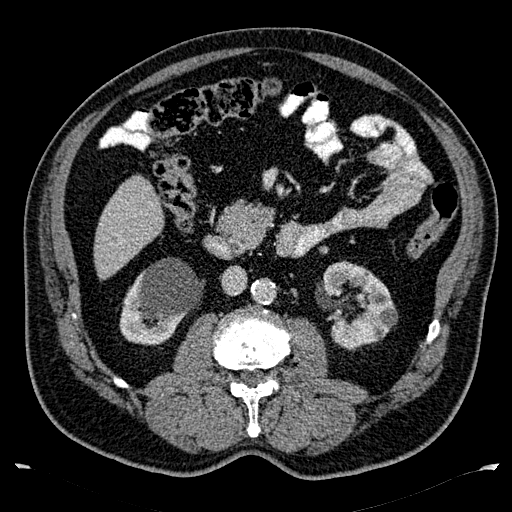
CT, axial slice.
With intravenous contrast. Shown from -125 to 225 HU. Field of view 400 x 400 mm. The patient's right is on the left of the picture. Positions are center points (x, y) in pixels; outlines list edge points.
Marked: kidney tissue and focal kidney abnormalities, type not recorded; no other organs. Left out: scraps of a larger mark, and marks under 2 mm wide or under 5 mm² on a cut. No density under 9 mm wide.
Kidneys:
Right kidney tissue: outline (142, 273) (144, 274) (142, 279) (140, 300) (142, 311) (147, 316) (144, 321) (144, 323) (146, 325) (151, 327) (156, 327) (158, 325) (158, 322) (156, 320) (149, 319) (148, 316) (171, 315) (186, 311) (184, 317) (176, 324) (175, 329) (167, 340) (157, 346) (147, 346) (140, 344) (134, 340) (130, 340) (126, 338) (120, 331) (122, 308) (126, 306) (124, 303) (125, 299). Left kidney tissue: outline (337, 263) (348, 263) (364, 268) (367, 270) (364, 274) (367, 276) (370, 273) (381, 282) (389, 293) (393, 307) (384, 308) (380, 312) (379, 320) (382, 324) (376, 325) (373, 329) (374, 335) (378, 338) (375, 342) (362, 345) (356, 348) (348, 348) (336, 342) (333, 338) (333, 329) (336, 328) (338, 330) (340, 328) (340, 326) (335, 324) (335, 317) (340, 315) (347, 321) (349, 321) (361, 312) (366, 304) (365, 297) (360, 293) (360, 291) (357, 288) (352, 285) (346, 285) (342, 289) (342, 291) (339, 291) (337, 294) (330, 294) (326, 291) (324, 285) (324, 273) (330, 266), at the level of its interpolar region.
- Focal abnormality of the right kidney, at center (124, 305); only its edge is cut here.
- Focal abnormality of the right kidney, anteromedial part, 52 mm, outline (169, 257) (174, 257) (184, 261) (193, 268) (198, 280) (197, 297) (194, 304) (182, 313) (162, 316) (146, 316) (142, 312) (140, 301) (143, 275) (148, 268) (151, 265) (153, 265) (156, 261); average density 10 HU, close to water in density.
- Left renal focal abnormality, at center (337, 327); smaller than 5 mm in this plane.
- The left kidney has a focal abnormality of 27 mm, posterolateral part, outline (386, 307) (393, 307) (395, 309) (398, 315) (398, 323) (389, 329) (385, 325) (383, 327) (385, 330) (385, 334) (381, 339) (378, 339) (374, 336) (373, 328) (375, 325) (380, 325) (382, 323) (379, 321) (379, 314) (380, 311) (383, 308); about 25 HU inside, hypodense to the adjacent parenchyma (115 HU).
- The left kidney has a focal abnormality of 12 mm, at center (380, 298); about 10 HU inside, lower than the kidney tissue beside it (about 105 HU).